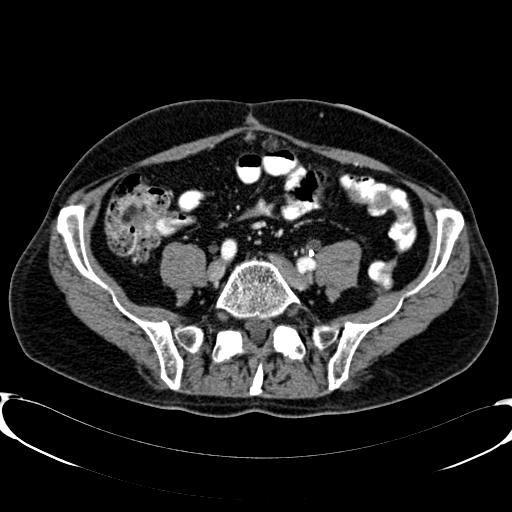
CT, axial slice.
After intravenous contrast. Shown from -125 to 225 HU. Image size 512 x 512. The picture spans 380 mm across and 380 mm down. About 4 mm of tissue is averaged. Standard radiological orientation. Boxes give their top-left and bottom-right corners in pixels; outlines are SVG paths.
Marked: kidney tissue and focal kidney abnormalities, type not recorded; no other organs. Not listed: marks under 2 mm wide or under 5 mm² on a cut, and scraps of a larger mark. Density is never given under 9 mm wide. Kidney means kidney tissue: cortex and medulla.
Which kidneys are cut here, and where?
The slice lies below the level of the kidneys, by roughly 8 cm; no kidney tissue is cut.
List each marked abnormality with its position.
None.